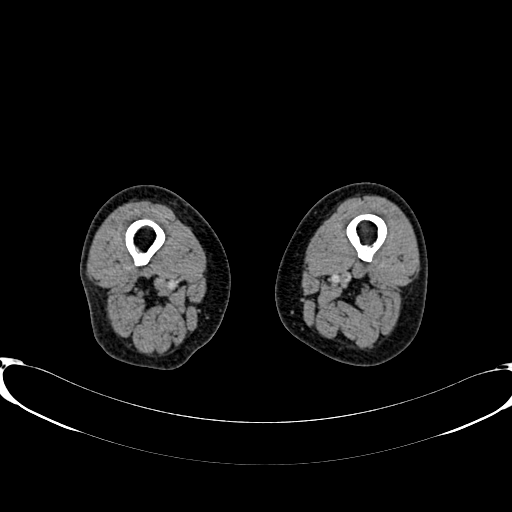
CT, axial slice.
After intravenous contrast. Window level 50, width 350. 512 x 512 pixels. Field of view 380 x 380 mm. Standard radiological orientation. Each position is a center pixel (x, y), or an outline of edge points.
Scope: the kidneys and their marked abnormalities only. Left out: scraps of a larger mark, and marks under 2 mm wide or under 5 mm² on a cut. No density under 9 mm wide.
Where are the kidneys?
The slice lies below the level of the kidneys, by about 42 cm; no kidney tissue is cut.
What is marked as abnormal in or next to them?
None.